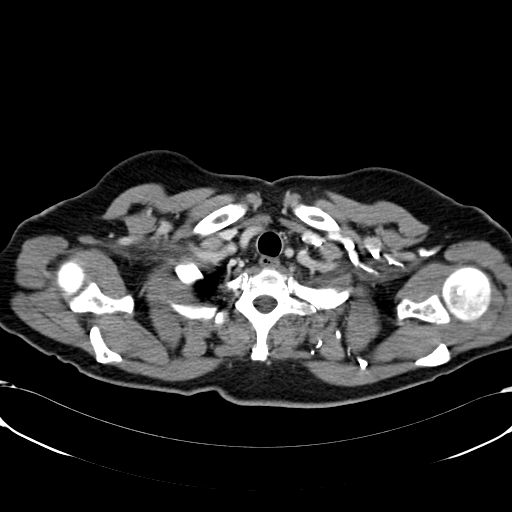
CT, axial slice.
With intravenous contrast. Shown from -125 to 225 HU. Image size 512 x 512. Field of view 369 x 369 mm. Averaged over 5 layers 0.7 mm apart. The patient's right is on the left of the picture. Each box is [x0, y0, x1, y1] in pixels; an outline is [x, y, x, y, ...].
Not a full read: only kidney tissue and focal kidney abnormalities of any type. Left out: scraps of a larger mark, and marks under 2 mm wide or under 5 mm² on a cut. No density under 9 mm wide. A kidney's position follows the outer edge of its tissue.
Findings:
The slice lies above the level of the kidneys, by roughly 24 cm; no kidney tissue is cut.